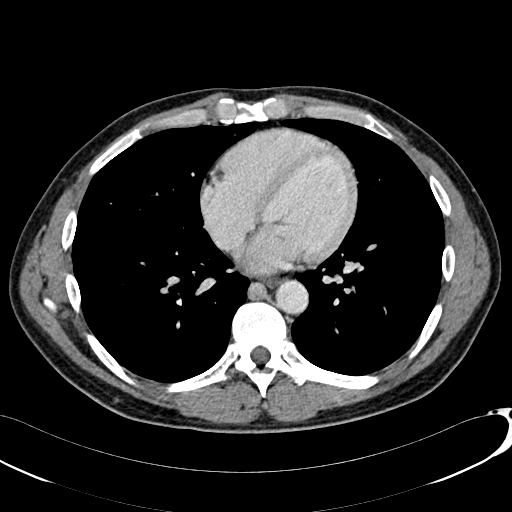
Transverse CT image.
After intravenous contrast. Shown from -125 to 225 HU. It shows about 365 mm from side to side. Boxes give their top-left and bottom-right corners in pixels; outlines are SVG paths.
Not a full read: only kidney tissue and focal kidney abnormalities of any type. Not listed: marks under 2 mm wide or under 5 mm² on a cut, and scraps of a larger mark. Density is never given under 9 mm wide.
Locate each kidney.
The slice lies above the level of the kidneys, by roughly 10 cm; no kidney tissue is cut.
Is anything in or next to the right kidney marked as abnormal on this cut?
No.
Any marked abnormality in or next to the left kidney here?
No.